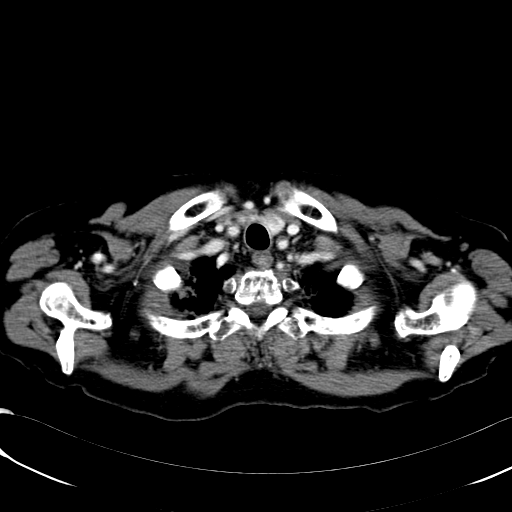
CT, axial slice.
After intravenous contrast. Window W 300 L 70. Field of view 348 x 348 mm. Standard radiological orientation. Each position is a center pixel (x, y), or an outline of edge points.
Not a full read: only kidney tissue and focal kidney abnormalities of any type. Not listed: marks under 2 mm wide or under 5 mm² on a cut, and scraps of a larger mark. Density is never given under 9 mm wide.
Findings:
The slice lies above the level of the kidneys, by roughly 25 cm; no kidney tissue is cut.